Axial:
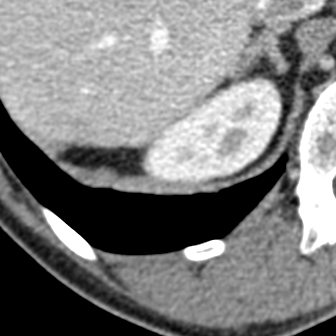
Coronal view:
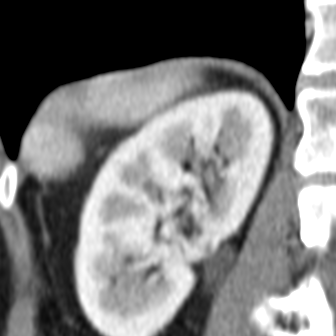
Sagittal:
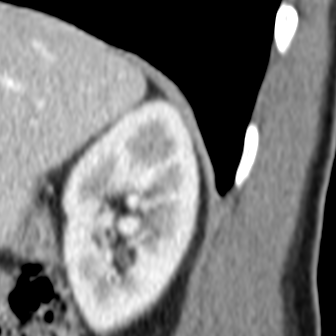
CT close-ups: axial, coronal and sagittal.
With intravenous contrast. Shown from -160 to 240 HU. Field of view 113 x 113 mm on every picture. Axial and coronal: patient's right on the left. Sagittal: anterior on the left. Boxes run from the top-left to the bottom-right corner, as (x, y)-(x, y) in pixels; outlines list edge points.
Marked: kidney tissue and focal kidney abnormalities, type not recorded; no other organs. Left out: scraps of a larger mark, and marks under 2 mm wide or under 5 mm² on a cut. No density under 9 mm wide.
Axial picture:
Right kidney tissue: (142, 77)-(284, 187); the slice crosses its upper third.
No focal abnormality is marked in the right kidney on this image.
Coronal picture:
Right kidney (73, 85)-(275, 335).
The right kidney shows no marked focal abnormality here.
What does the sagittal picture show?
Right kidney (61, 94)-(203, 335).
No focal abnormality is recorded in the right kidney on this cut.